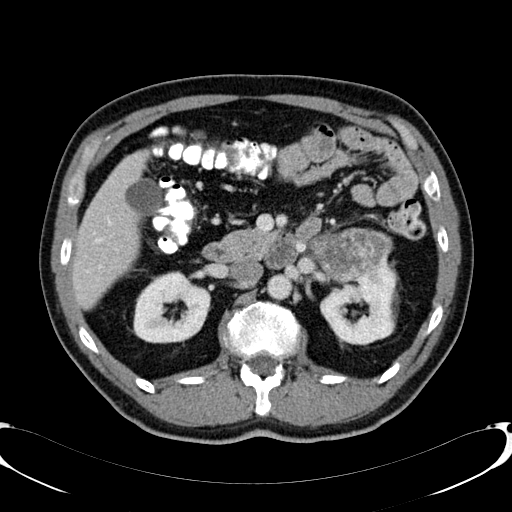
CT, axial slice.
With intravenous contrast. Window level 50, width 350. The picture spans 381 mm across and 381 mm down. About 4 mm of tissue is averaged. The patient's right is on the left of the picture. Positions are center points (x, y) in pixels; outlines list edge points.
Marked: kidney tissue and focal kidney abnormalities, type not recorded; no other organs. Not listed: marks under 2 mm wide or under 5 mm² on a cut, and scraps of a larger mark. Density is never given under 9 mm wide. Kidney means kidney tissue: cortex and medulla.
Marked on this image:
Right kidney tissue: outline (168, 273) (183, 274) (190, 285) (204, 289) (210, 294) (210, 309) (208, 310) (206, 320) (204, 321) (202, 328) (195, 335) (189, 337) (187, 340) (170, 341) (169, 343) (155, 343) (154, 341) (142, 340) (140, 337) (137, 336) (136, 332) (134, 331) (134, 320) (136, 319) (136, 308) (138, 298) (140, 297) (141, 293) (144, 291) (145, 288) (147, 288) (156, 278). Left kidney tissue: outline (386, 263) (388, 269) (396, 279) (396, 286) (392, 296) (392, 331) (390, 334) (369, 344) (354, 345) (347, 343) (336, 335) (324, 318) (321, 309) (322, 302) (332, 292) (342, 289) (356, 290) (359, 287) (358, 285) (354, 282) (357, 277) (364, 272) (368, 272) (381, 267).
The left kidney has a focal abnormality of 64 x 39 mm, anterior part, outline (352, 228) (365, 229) (368, 231) (379, 232) (387, 235) (391, 242) (391, 249) (386, 263) (382, 267) (369, 272) (365, 272) (354, 281) (339, 282) (329, 274) (324, 272) (317, 261) (314, 261) (307, 257) (305, 253) (308, 243) (312, 239) (317, 238) (321, 234) (325, 232) (340, 233); about 65 HU inside, lower than the kidney tissue beside it (about 140 HU).
The right kidney shows no marked focal abnormality here.